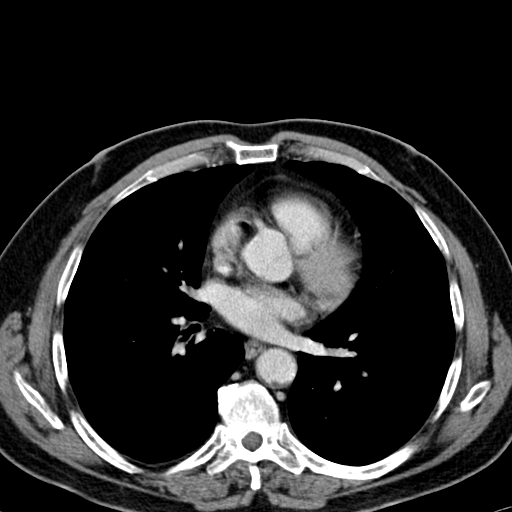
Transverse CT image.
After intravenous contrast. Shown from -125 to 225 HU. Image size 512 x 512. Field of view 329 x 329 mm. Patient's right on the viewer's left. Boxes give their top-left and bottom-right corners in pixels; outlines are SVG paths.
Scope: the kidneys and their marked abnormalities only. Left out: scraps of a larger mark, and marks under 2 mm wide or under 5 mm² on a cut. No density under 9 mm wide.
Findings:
This slice is roughly 10 cm above the level of the kidneys and shows no kidney.